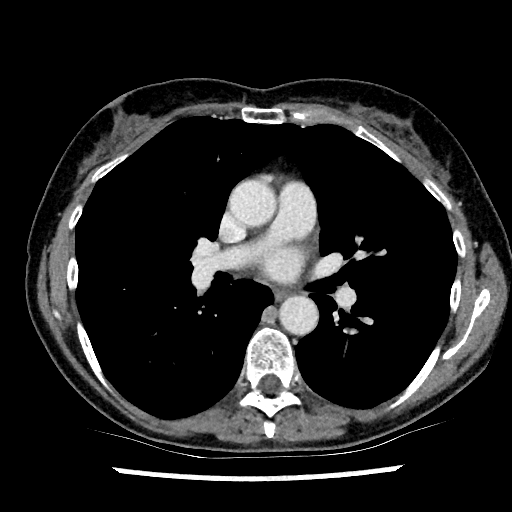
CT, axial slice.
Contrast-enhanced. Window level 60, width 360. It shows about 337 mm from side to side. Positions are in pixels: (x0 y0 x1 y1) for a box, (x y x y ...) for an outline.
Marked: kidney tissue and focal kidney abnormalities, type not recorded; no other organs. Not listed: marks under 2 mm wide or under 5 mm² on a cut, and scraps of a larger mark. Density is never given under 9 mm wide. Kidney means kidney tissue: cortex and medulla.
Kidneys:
This slice is roughly 14 cm above the level of the kidneys and shows no kidney.